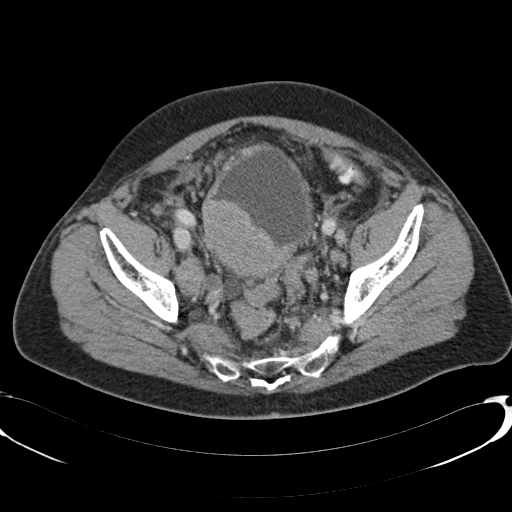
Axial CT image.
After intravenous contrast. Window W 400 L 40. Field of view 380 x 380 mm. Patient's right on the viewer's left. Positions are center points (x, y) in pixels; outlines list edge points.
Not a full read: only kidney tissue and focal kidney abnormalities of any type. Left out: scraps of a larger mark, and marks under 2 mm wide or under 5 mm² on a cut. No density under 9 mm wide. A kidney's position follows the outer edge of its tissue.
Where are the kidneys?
No kidney is on this slice, which lies about 12 cm below the level of the kidneys.
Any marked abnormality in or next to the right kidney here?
No.
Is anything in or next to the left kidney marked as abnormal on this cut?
No.